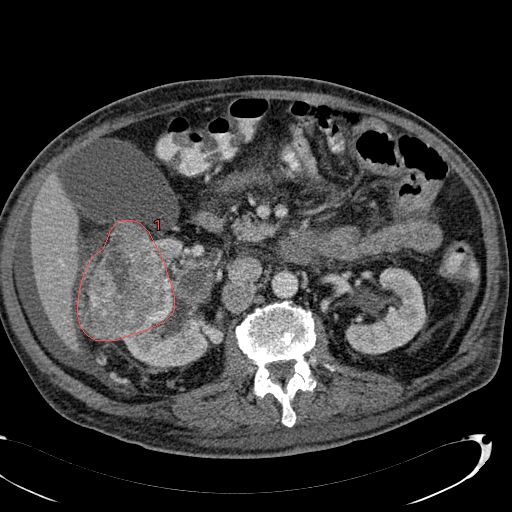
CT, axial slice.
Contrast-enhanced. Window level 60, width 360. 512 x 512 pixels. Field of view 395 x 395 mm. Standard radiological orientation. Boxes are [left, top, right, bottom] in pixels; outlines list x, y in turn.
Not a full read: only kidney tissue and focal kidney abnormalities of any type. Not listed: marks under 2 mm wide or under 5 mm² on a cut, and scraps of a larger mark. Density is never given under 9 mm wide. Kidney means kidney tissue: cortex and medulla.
Right kidney tissue: in two parts, outline [185, 328, 196, 328, 205, 337, 207, 342, 207, 350, 205, 354, 195, 360, 194, 362, 188, 364, 187, 366, 167, 368, 174, 369, 143, 369, 150, 368, 154, 366, 152, 364, 136, 359, 128, 350, 126, 343, 126, 335, 128, 334, 144, 330, 143, 336, 145, 338, 150, 336, 159, 336, 163, 340, 165, 340, 166, 338, 174, 337, 176, 334] and outline [161, 239, 174, 239, 183, 242, 183, 250, 181, 251, 179, 257, 171, 262, 167, 266, 166, 269, 159, 254, 153, 244, 153, 241]. The left renal parenchyma is at [344, 266, 428, 356]; the slice crosses its interpolar region.
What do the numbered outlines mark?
1. 95 mm lesion of the right kidney, about 65 HU inside.